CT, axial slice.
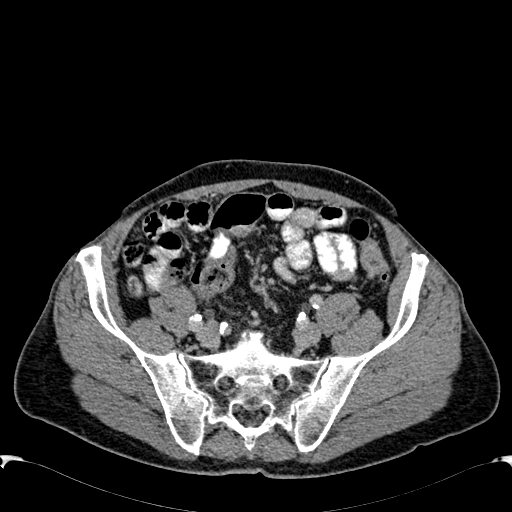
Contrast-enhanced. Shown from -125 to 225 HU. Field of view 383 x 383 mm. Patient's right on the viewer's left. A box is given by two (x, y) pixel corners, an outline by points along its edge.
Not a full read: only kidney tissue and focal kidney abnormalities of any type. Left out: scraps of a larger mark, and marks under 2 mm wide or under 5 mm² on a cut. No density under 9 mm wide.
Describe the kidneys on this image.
The slice lies below the level of the kidneys, by roughly 9 cm; no kidney tissue is cut.